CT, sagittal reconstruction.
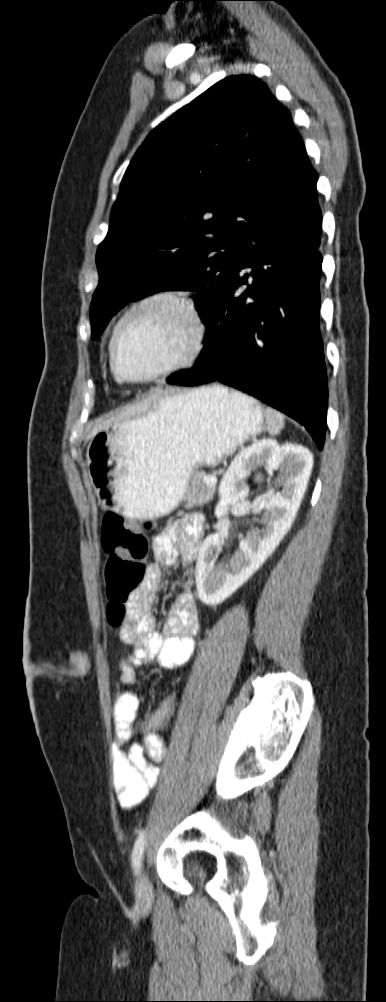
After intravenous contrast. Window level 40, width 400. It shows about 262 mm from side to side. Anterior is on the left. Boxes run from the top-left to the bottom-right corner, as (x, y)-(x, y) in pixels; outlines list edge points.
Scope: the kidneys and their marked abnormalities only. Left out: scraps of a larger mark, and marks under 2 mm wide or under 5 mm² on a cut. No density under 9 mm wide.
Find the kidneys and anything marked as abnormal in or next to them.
Left kidney tissue: (193, 435)-(316, 607).
No focal abnormality is marked in the left kidney on this image.